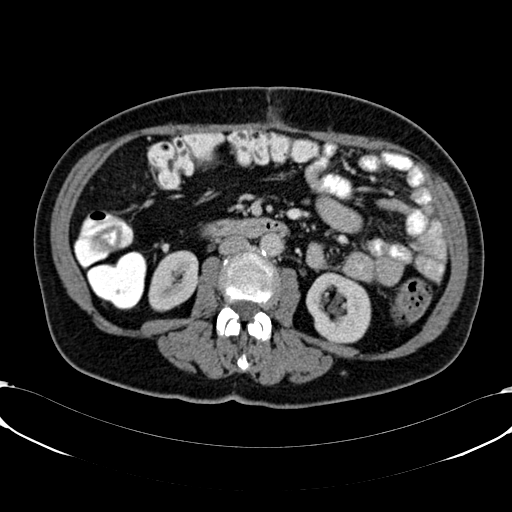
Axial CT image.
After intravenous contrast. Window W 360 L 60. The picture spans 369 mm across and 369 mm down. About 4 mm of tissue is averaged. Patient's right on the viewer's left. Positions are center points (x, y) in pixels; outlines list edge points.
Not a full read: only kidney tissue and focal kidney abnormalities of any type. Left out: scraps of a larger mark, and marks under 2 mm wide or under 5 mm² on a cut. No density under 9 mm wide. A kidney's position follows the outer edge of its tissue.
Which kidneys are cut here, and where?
Right kidney tissue: outline (177, 251) (191, 252) (199, 262) (198, 282) (195, 291) (189, 299) (181, 304) (174, 306) (169, 310) (154, 310) (149, 304) (149, 287) (152, 281) (153, 274) (158, 264) (167, 255), at the level of its lower pole. Left kidney tissue: outline (326, 273) (336, 273) (351, 279) (358, 283) (366, 291) (371, 302) (371, 322) (368, 330) (360, 340) (348, 344) (333, 343) (323, 338) (316, 330) (313, 321) (313, 316) (307, 307) (306, 297) (313, 283) (320, 276); the slice crosses its lower pole.
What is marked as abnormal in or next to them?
None to list on this cut.